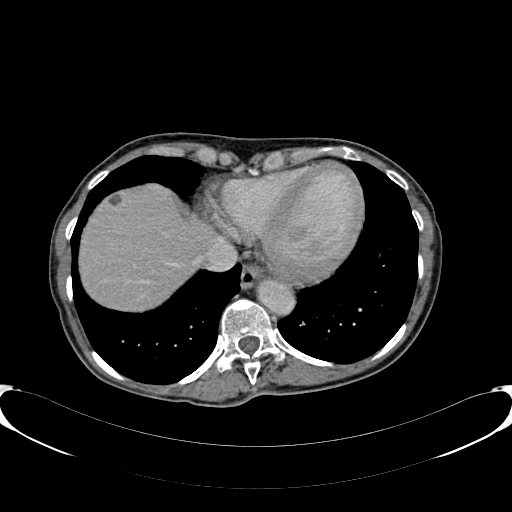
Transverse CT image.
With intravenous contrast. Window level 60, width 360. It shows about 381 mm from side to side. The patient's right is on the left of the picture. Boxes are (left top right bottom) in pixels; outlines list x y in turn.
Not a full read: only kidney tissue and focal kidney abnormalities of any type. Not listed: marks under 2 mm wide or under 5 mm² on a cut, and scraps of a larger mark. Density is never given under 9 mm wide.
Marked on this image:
This slice is about 5 cm above the level of the kidneys and shows no kidney.